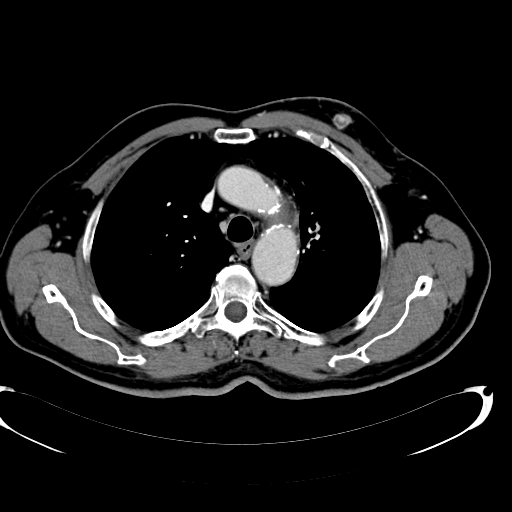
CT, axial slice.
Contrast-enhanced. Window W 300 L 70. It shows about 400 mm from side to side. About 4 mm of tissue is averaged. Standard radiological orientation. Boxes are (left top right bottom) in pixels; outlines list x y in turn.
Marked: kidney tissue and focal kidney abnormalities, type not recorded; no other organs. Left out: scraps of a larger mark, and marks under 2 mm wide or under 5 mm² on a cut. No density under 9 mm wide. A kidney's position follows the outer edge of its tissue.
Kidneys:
This slice is about 22 cm above the level of the kidney and shows no kidney.